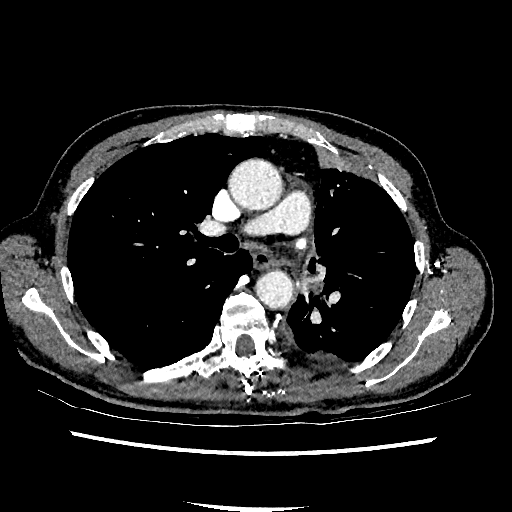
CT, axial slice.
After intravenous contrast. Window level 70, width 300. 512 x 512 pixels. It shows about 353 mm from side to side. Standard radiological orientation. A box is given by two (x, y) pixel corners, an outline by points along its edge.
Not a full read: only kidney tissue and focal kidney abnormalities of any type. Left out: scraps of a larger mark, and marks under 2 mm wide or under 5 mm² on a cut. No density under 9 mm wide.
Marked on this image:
No kidney is on this slice, which lies about 15 cm above the level of the kidneys.